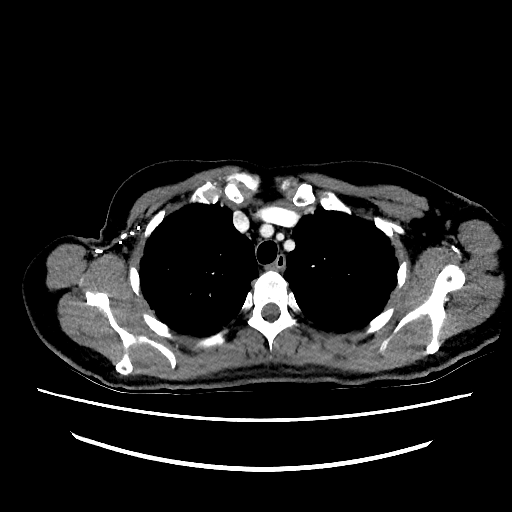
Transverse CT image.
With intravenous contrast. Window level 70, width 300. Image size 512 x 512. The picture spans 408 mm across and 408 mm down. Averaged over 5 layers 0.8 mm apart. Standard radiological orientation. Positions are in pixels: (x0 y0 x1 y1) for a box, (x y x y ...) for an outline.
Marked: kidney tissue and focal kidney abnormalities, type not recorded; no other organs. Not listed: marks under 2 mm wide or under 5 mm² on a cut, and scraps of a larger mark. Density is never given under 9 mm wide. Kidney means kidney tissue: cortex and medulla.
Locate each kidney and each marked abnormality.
The slice lies above the level of the kidneys, by about 22 cm; no kidney tissue is cut.